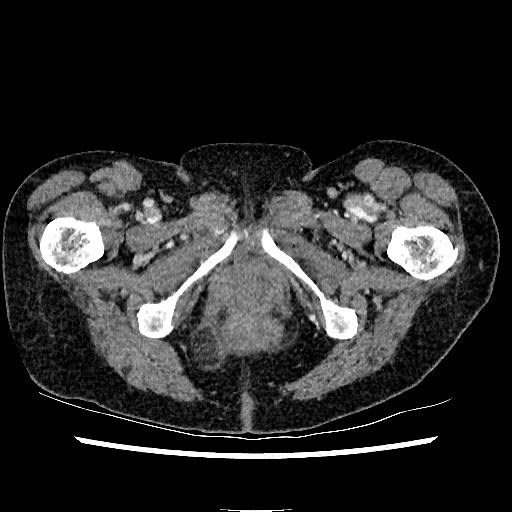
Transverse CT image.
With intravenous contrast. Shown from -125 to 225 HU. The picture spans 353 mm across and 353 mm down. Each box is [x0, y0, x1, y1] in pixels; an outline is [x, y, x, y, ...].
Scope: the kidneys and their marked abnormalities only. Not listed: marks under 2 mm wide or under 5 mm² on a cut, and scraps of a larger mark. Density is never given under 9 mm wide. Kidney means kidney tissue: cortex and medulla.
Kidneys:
This slice is about 19 cm below the level of the kidneys and shows no kidney.